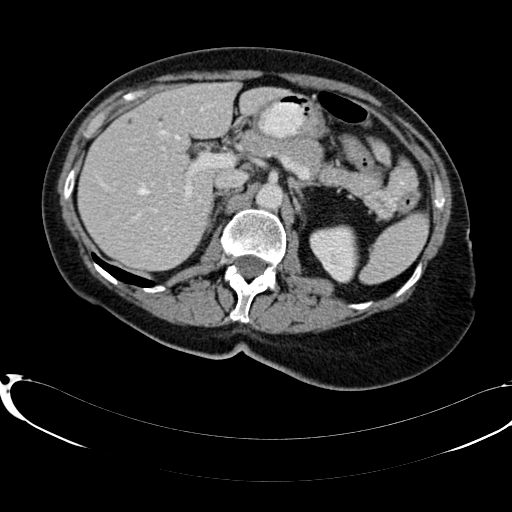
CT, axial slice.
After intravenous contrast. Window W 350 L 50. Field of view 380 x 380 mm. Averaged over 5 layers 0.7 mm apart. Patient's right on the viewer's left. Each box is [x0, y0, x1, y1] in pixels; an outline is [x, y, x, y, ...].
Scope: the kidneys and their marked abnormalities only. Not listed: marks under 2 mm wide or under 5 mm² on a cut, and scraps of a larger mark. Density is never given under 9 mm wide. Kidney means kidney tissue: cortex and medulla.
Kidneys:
No right kidney on this image. The left renal parenchyma is at [308, 224, 362, 284]; the slice crosses its upper third.
No abnormality is recorded in the left kidney on this cut.